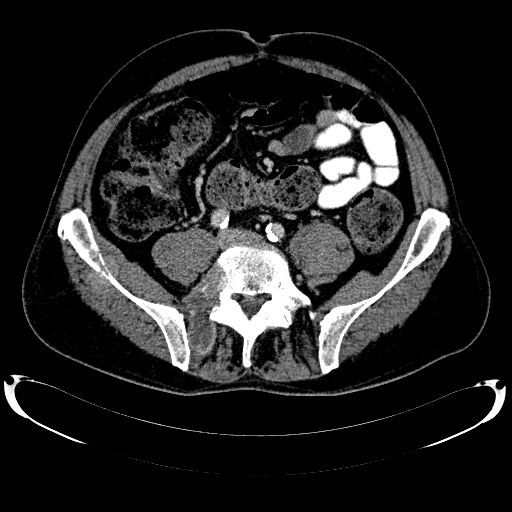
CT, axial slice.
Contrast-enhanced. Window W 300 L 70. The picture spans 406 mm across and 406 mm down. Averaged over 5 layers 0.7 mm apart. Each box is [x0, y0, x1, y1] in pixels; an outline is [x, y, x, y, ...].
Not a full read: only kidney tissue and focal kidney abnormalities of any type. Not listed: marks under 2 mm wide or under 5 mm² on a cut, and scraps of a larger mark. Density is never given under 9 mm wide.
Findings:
The slice lies below the level of the kidneys, by roughly 5 cm; no kidney tissue is cut.